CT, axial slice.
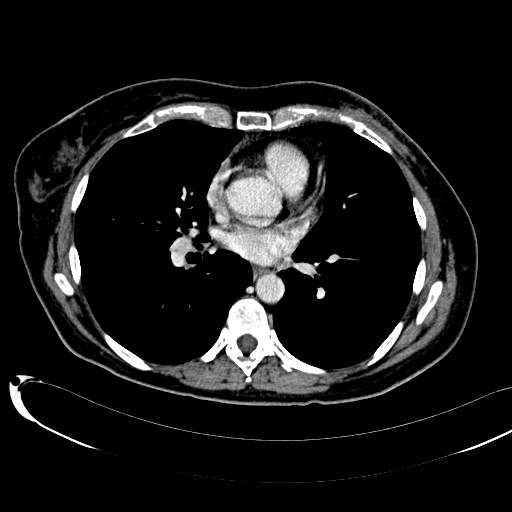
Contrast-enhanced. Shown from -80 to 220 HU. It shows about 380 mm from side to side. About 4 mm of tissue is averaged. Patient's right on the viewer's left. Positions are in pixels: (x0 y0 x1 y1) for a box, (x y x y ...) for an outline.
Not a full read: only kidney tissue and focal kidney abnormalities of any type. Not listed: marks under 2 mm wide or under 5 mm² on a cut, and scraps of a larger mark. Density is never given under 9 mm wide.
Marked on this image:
No kidney is on this slice, which lies roughly 11 cm above the level of the kidneys.